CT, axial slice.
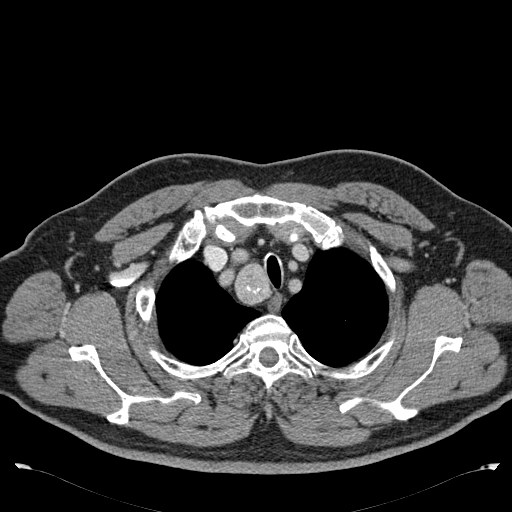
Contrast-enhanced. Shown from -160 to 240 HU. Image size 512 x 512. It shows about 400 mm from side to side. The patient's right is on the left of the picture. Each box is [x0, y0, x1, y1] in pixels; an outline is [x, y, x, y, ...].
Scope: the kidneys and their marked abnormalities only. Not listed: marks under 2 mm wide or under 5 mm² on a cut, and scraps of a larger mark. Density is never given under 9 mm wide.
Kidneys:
The slice lies above the level of the kidneys, by roughly 24 cm; no kidney tissue is cut.